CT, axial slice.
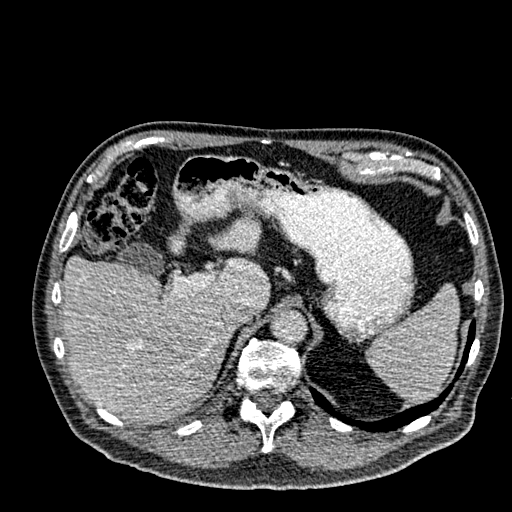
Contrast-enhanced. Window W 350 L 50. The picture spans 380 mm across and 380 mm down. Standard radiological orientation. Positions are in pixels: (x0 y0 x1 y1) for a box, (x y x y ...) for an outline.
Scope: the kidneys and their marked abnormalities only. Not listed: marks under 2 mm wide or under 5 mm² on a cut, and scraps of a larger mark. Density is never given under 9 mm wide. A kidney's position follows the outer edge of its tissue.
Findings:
The slice lies above the level of the kidney, by less than 3 cm; no kidney tissue is cut.